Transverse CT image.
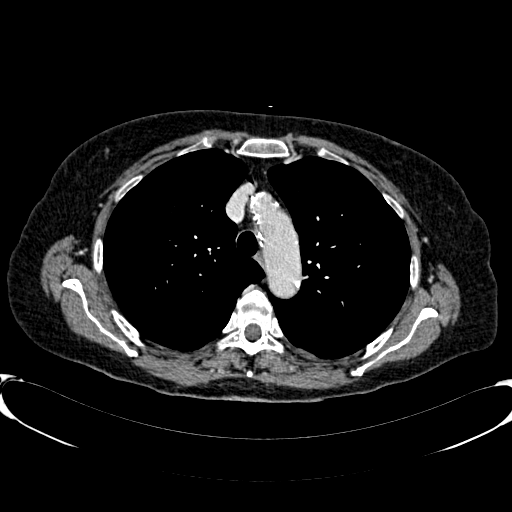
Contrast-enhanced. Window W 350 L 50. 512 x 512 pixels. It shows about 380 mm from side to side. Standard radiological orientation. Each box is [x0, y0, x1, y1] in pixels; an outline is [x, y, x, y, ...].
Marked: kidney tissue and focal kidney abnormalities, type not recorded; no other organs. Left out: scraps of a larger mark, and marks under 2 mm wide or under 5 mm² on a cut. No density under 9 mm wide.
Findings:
This slice is roughly 23 cm above the level of the kidney and shows no kidney.